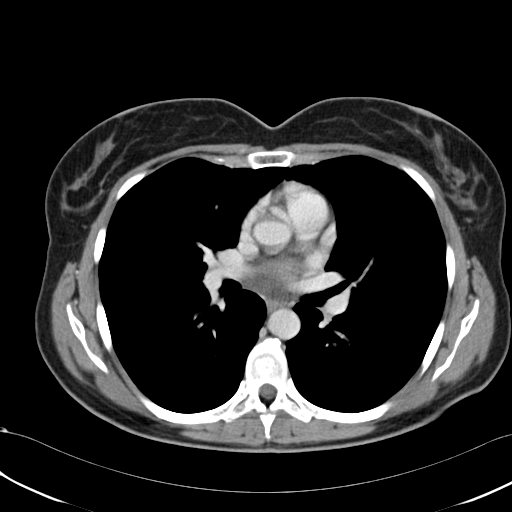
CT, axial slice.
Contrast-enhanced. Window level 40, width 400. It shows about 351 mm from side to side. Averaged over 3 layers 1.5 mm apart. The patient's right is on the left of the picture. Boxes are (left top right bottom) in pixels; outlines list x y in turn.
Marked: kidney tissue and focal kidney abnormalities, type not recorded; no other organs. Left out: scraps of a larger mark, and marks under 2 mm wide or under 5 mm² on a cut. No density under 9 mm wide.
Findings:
This slice is roughly 12 cm above the level of the kidneys and shows no kidney.